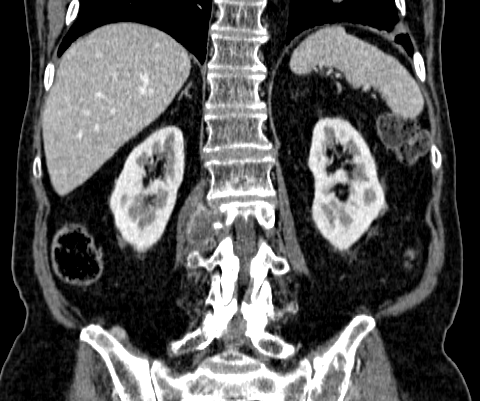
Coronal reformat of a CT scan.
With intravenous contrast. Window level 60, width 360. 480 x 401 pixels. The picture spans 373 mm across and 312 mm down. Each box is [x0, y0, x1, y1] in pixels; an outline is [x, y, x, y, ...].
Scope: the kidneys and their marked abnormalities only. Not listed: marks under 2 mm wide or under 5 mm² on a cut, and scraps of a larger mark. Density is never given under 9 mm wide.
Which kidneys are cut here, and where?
Right kidney tissue: [108, 123, 187, 255]. Left kidney [306, 116, 387, 251].
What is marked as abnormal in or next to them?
0.8 x 0.8 cm focal abnormality of the right kidney, lateral lower pole, at [115, 236, 127, 246].
Focal abnormality of the left kidney, lateral part, 1.0 x 0.4 cm, at [377, 204, 388, 217].